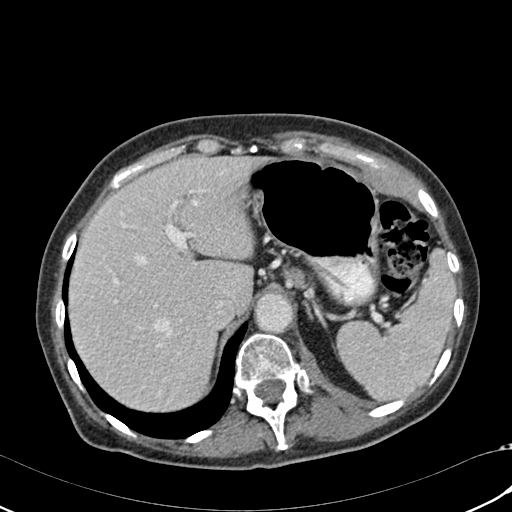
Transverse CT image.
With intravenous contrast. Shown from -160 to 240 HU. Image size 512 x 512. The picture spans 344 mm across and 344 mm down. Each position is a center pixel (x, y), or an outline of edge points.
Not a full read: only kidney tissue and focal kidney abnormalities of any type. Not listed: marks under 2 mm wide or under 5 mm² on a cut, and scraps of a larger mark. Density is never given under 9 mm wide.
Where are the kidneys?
The slice lies above the level of the kidneys, by less than 3 cm; no kidney tissue is cut.
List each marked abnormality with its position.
None.